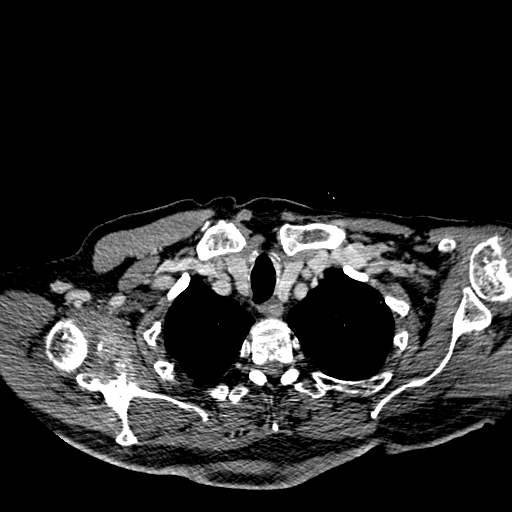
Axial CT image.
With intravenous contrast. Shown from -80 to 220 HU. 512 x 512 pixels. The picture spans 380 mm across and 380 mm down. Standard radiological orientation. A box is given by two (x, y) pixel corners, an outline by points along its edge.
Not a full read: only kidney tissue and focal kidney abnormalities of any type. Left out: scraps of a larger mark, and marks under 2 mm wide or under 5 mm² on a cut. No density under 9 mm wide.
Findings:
No kidney is on this slice, which lies roughly 25 cm above the level of the kidney.